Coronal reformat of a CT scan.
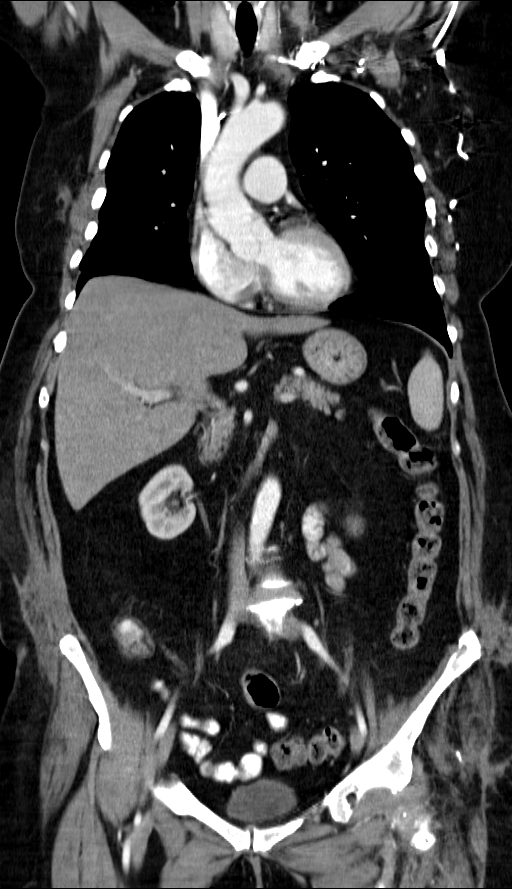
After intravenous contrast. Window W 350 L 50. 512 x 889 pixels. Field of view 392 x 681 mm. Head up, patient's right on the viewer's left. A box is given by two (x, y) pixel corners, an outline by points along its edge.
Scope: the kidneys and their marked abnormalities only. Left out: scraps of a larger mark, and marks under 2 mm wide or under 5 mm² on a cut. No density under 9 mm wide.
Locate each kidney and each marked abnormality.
Right kidney tissue: outline (169, 466) (177, 466) (183, 468) (193, 480) (193, 490) (190, 497) (191, 500) (195, 504) (195, 518) (188, 529) (180, 535) (173, 539) (161, 540) (150, 534) (141, 516) (141, 503) (139, 497) (140, 492) (153, 477) (161, 470). Left kidney tissue: (351, 521)-(363, 533).
No abnormality is recorded in either kidney on this cut.